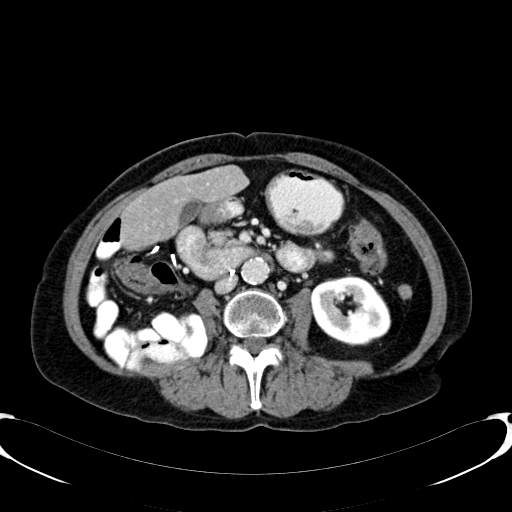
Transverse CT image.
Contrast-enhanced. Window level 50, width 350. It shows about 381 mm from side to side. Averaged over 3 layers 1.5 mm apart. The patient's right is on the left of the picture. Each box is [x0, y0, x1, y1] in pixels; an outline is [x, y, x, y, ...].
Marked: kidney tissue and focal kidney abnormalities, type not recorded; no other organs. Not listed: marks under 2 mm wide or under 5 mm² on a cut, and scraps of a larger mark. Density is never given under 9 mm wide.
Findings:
There is no right kidney. Left kidney [310, 275, 392, 346].
No focal abnormality is marked in the left kidney on this image.